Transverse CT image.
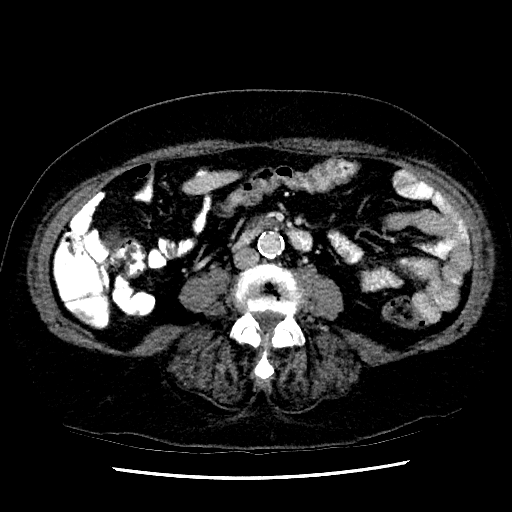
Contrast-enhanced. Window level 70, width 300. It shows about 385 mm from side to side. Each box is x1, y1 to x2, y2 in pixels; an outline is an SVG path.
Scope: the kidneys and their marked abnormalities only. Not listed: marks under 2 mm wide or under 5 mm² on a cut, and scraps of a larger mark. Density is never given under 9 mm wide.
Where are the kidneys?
This slice is less than 3 cm below the level of the kidneys and shows no kidney.
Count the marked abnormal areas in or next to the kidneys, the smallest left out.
None.